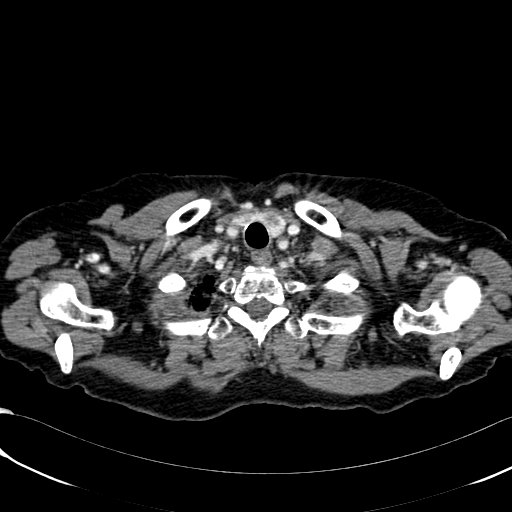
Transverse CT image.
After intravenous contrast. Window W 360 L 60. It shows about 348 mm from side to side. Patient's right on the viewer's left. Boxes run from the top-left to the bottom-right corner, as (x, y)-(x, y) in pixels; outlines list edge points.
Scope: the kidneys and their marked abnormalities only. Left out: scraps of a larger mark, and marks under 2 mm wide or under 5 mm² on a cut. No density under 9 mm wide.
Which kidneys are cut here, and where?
The slice lies above the level of the kidneys, by roughly 26 cm; no kidney tissue is cut.
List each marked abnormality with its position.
None.